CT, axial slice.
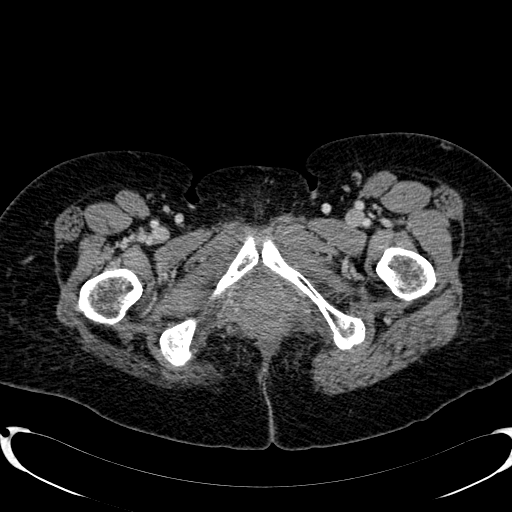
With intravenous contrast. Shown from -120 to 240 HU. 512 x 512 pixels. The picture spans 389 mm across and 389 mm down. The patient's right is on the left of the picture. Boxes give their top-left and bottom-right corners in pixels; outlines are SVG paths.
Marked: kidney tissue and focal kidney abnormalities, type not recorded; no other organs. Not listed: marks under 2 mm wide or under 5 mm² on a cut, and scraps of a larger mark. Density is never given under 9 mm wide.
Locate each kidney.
No kidney is on this slice, which lies about 22 cm below the level of the kidneys.
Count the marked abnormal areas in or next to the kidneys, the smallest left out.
None.